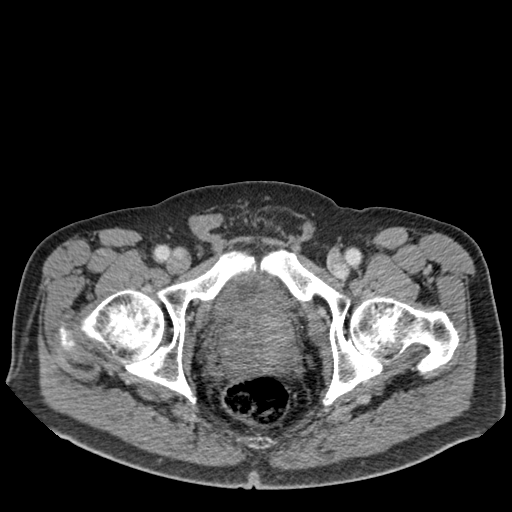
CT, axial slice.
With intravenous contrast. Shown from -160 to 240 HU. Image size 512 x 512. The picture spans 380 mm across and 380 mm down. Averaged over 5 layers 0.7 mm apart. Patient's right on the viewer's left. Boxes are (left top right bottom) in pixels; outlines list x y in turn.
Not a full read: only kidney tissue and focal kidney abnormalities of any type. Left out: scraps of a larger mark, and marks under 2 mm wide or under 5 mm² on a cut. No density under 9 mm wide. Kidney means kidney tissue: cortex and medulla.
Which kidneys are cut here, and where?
No kidney is on this slice, which lies roughly 17 cm below the level of the kidney.
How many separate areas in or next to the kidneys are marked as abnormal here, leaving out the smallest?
None.